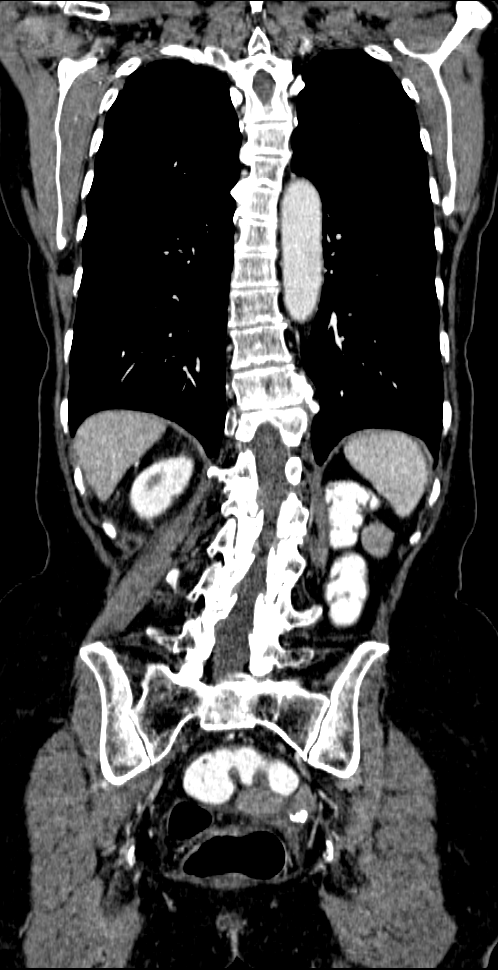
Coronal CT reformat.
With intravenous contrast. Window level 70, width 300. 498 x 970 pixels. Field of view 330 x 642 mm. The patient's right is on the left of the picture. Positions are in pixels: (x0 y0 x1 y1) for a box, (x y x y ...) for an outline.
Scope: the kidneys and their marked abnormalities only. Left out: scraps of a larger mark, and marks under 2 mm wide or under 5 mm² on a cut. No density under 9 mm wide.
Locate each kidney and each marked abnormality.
Right kidney tissue: outline (174 458 188 458 194 465 191 472 189 482 182 491 179 498 168 505 160 514 157 514 153 517 140 516 135 510 135 507 132 503 132 485 147 467 158 462 164 462 166 460 172 460). The left kidney is not seen on this cut.
No focal lesion is recorded in the right kidney on this cut.